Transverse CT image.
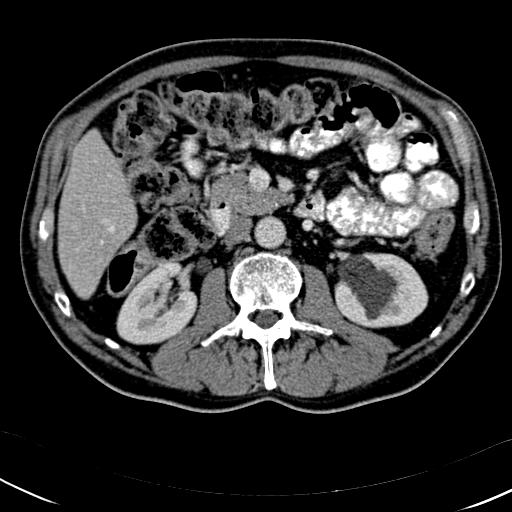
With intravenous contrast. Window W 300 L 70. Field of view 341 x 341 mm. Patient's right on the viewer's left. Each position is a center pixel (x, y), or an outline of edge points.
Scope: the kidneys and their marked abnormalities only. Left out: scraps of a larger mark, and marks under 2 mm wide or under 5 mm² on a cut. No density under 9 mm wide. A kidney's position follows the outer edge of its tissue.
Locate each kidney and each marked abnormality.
Right kidney tissue: outline (165, 261) (174, 261) (175, 263) (179, 263) (180, 266) (188, 272) (189, 289) (194, 293) (195, 296) (194, 314) (192, 315) (191, 320) (180, 332) (178, 332) (176, 335) (171, 336) (170, 338) (163, 339) (162, 341) (157, 342) (156, 344) (134, 344) (133, 342) (126, 341) (117, 332) (117, 320) (118, 315) (120, 313) (120, 309) (122, 308) (123, 303) (126, 301) (131, 291) (134, 289) (135, 285) (139, 284) (144, 278) (146, 278) (150, 273) (154, 272). Left kidney tissue: outline (369, 252) (385, 252) (401, 258) (408, 263) (418, 274) (423, 285) (426, 287) (426, 291) (429, 294) (429, 302) (427, 304) (427, 307) (425, 307) (424, 310) (412, 321) (400, 325) (362, 325) (350, 320) (339, 308) (336, 300) (336, 286) (339, 282) (387, 284) (391, 284) (394, 282) (394, 280) (391, 277) (377, 271) (366, 260) (364, 254), cut through its interpolar region.
The right kidney shows no marked abnormality here.